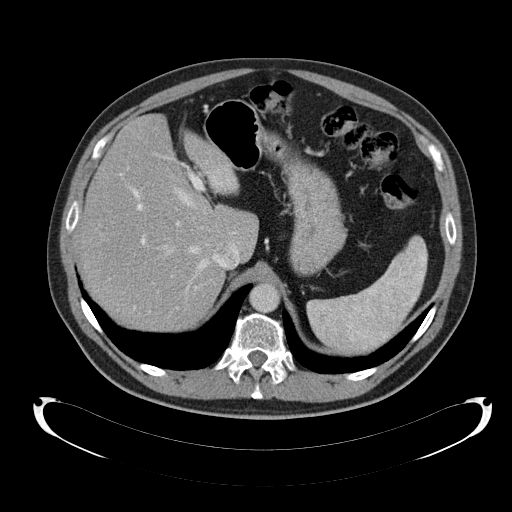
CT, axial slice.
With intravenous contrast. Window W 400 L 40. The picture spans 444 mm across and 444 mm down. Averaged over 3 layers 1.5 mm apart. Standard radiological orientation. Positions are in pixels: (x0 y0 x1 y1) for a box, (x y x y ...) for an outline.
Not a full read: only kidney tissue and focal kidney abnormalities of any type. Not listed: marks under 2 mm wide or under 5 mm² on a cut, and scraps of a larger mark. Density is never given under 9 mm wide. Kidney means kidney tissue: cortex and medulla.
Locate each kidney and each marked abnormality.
This slice is about 3 cm above the level of the kidneys and shows no kidney.